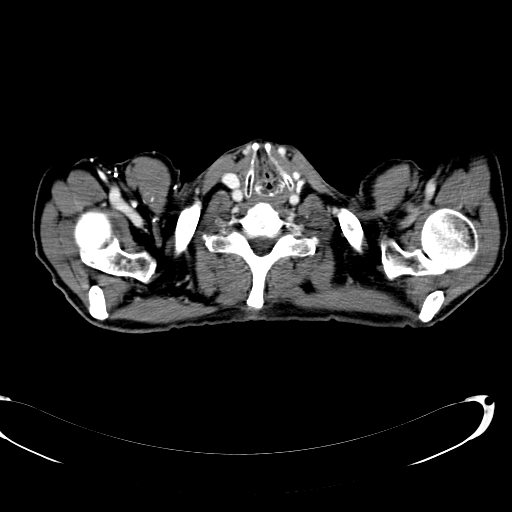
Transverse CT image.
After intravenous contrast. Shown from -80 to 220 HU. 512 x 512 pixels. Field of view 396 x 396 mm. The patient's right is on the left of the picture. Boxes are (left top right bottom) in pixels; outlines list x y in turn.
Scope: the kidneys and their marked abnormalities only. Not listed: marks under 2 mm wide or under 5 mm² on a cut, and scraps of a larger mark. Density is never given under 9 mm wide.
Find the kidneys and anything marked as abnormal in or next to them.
The slice lies above the level of the kidney, by about 28 cm; no kidney tissue is cut.